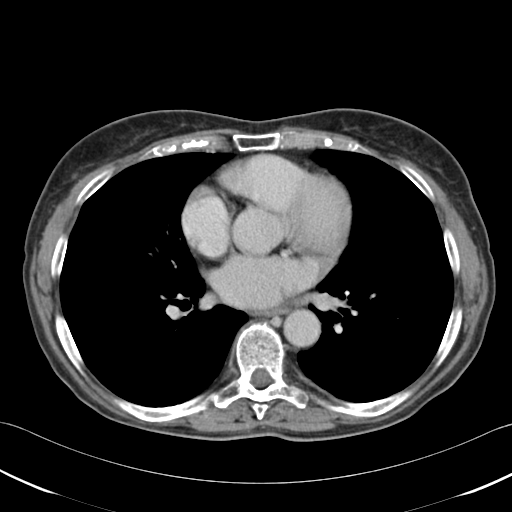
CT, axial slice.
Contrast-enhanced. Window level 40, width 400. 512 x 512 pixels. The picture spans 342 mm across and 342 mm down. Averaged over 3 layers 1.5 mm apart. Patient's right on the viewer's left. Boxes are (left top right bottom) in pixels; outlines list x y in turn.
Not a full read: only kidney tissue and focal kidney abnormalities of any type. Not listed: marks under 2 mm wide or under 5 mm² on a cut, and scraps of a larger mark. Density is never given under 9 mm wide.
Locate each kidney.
This slice is roughly 12 cm above the level of the kidneys and shows no kidney.
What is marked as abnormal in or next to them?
None.